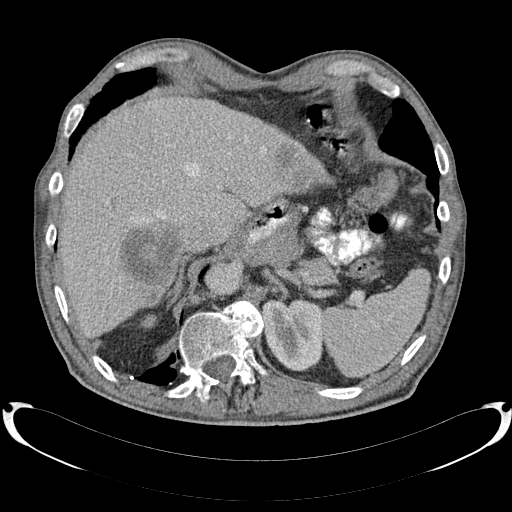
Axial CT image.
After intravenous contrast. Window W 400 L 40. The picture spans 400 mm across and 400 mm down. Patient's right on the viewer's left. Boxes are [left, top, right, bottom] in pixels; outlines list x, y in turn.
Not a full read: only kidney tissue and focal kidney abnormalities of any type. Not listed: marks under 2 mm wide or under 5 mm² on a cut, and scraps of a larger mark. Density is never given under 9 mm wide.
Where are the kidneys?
Right kidney tissue: [139, 314, 158, 331]. The left renal parenchyma is at [261, 298, 324, 373], at the level of its upper pole.
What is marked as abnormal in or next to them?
No lesion is recorded in either kidney on this cut.